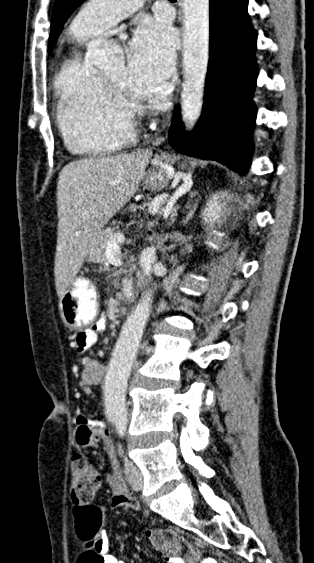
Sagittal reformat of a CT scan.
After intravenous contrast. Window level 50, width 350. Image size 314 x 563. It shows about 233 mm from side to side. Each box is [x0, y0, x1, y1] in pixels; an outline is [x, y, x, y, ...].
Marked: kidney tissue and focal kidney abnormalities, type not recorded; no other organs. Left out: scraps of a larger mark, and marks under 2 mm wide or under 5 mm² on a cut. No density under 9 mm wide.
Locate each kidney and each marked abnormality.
Left kidney tissue: [200, 192, 226, 229].
No lesion is recorded in the left kidney on this cut.